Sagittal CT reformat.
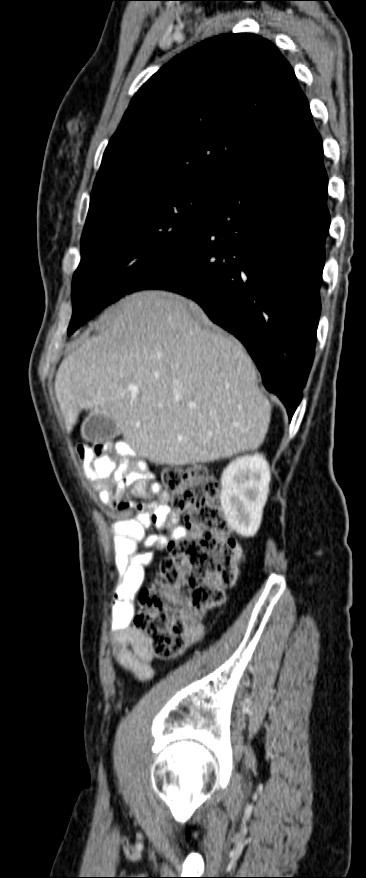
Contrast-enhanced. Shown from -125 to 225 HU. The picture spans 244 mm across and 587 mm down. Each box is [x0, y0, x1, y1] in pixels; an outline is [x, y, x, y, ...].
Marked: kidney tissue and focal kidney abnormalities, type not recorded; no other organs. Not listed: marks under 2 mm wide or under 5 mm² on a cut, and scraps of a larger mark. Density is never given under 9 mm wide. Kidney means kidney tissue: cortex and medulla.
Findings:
Right kidney [217, 452, 272, 539].
No lesion is recorded in the right kidney on this cut.